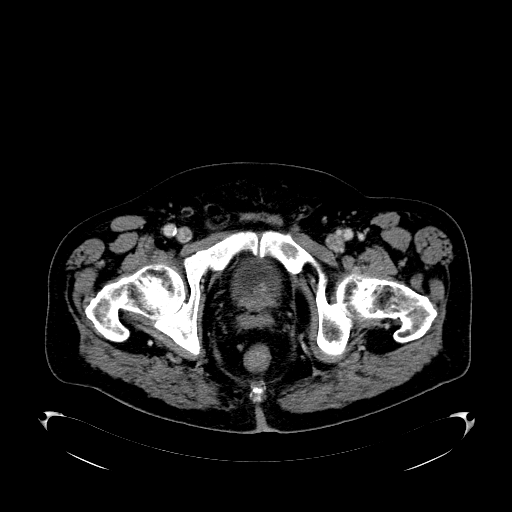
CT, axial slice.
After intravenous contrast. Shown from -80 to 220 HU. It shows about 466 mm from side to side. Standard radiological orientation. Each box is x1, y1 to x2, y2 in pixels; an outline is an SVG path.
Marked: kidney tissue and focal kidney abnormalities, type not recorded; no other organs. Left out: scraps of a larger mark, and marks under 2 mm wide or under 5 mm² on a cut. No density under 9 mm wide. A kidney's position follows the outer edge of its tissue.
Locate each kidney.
This slice is about 22 cm below the level of the kidneys and shows no kidney.
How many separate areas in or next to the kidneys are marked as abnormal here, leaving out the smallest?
None.